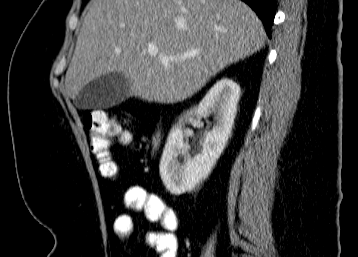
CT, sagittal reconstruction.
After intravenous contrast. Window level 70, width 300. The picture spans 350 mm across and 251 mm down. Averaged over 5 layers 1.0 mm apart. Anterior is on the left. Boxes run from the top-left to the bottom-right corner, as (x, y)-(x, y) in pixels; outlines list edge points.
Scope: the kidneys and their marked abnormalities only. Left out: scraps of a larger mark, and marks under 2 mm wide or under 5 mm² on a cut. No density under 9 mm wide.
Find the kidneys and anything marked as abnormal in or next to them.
Right kidney tissue: outline (222, 79) (231, 80) (239, 85) (240, 89) (240, 96) (236, 104) (236, 111) (233, 118) (232, 128) (226, 144) (222, 152) (213, 164) (210, 172) (194, 189) (181, 193) (179, 195) (172, 195) (166, 187) (160, 174) (160, 159) (163, 155) (166, 141) (170, 137) (169, 136) (171, 130) (174, 128) (186, 111) (199, 106) (216, 83) (218, 83).
No focal abnormality is recorded in the right kidney on this cut.